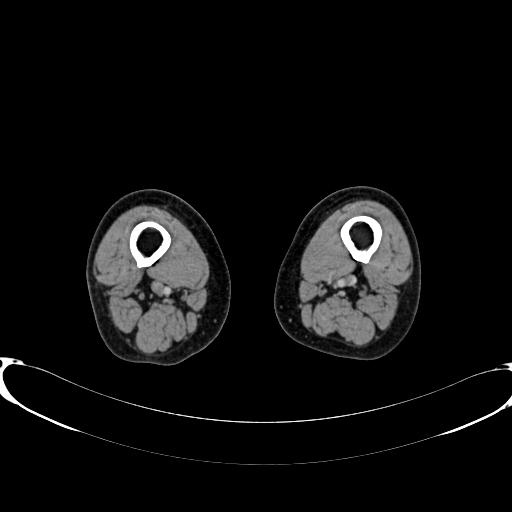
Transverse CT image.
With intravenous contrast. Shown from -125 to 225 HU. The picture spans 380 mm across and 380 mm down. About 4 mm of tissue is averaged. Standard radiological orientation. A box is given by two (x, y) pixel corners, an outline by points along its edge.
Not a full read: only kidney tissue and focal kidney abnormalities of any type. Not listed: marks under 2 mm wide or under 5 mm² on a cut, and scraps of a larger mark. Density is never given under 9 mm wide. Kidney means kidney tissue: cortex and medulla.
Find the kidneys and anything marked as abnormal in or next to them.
The slice lies below the level of the kidneys, by about 44 cm; no kidney tissue is cut.